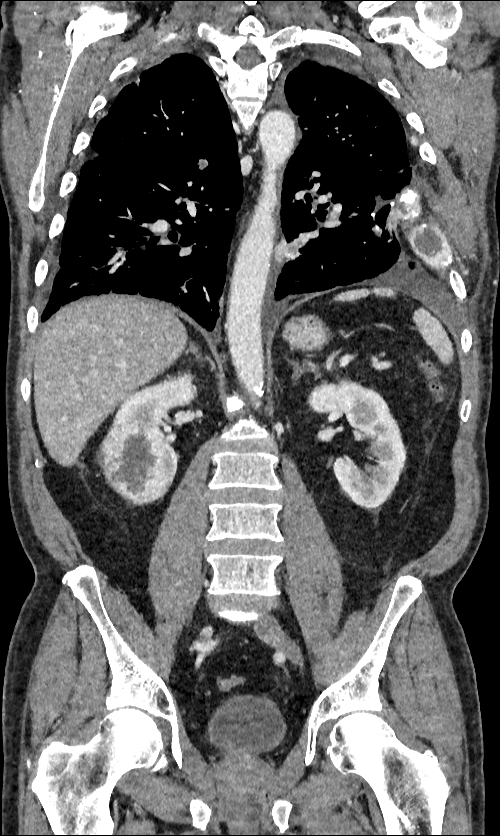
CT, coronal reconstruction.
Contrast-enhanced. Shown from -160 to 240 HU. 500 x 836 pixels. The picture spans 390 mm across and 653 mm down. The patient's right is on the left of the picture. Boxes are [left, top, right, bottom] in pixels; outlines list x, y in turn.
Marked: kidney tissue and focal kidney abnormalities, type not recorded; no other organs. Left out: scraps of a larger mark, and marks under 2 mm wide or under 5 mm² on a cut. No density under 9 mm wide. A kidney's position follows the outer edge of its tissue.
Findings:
Right kidney [100, 372, 198, 506]. Left kidney [306, 379, 408, 512].
Focal lesion of the right kidney, lower pole, 47 x 32 mm, outline [139, 433, 143, 433, 150, 442, 150, 451, 154, 456, 155, 462, 154, 466, 151, 467, 147, 472, 147, 476, 145, 478, 146, 483, 144, 484, 145, 491, 141, 493, 131, 493, 128, 491, 127, 485, 125, 483, 116, 482, 111, 478, 111, 475, 112, 471, 117, 470, 122, 463, 121, 462, 113, 462, 122, 455, 124, 441, 129, 436, 137, 435]; mean about 25 HU, lower than the kidney tissue beside it (about 140 HU).
The left kidney shows no marked focal lesion here.